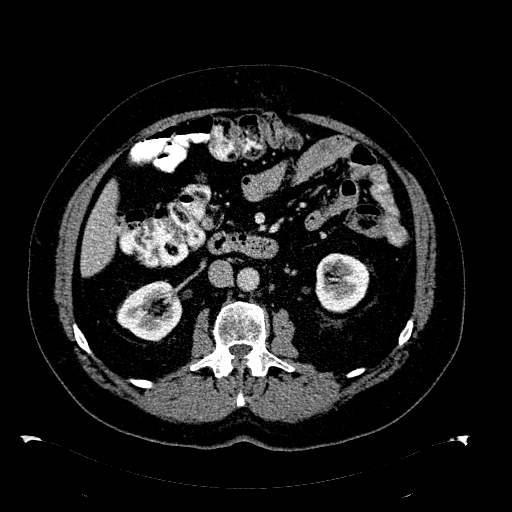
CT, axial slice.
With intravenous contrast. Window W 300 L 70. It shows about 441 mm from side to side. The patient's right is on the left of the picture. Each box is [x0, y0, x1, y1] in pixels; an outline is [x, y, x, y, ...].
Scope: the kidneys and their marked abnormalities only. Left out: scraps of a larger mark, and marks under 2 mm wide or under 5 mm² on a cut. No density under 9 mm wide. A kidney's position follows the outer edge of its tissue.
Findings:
Right kidney tissue: [115, 280, 184, 342]. Left kidney [314, 251, 371, 313], cut through its lower pole.
No abnormality is recorded in the right kidney on this cut.